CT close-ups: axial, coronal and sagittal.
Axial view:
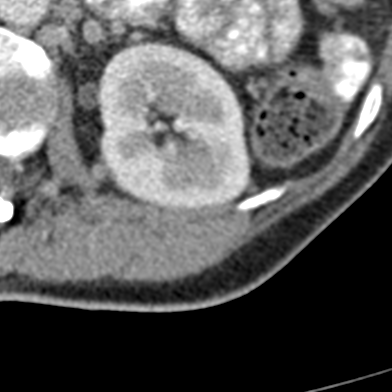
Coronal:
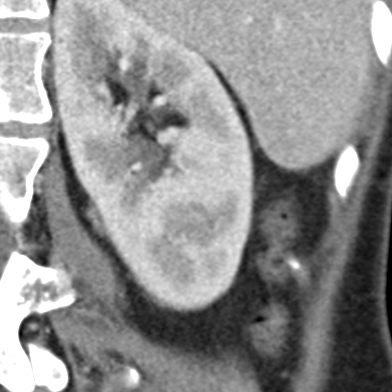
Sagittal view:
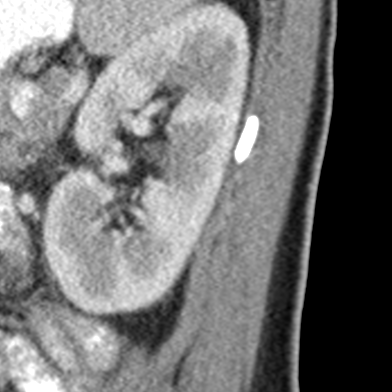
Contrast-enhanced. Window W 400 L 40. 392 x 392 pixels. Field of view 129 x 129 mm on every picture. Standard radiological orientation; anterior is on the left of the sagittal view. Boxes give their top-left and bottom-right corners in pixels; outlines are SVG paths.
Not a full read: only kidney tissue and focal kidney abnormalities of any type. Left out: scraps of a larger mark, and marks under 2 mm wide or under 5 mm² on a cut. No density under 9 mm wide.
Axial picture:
Left kidney tissue: outline M142 44H166L168 46H175L187 53L197 55L200 59L207 62L212 69H215L218 74L227 81L228 85L234 89L239 110L243 113V136L246 154L250 157L251 167L250 184L246 190L235 199L225 203L204 205L202 207H170L168 205L140 200L136 196L125 192L114 181L113 176L103 160L102 141L105 126L101 113V87L104 71L116 55L128 50L131 46H140Z.
No focal abnormality is marked in the left kidney on this image.
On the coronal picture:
Left kidney tissue: outline M58 0H119L128 11L137 14L145 19L151 26L195 50L216 74L236 108L244 125L252 152V224L233 280L225 292L207 305L192 309H180L162 303L154 297L134 276L115 248L103 226L101 213L91 203L86 190L79 181L71 159L65 130L59 119L56 96L54 76V12Z.
No focal abnormality is marked in the left kidney on this image.
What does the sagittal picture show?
Left kidney tissue: outline M210 3L224 4L242 20L246 29L250 49V60L242 108L238 118L233 145L223 177L219 184L215 204L194 246L190 258L184 265L172 287L164 296L153 304L129 313L95 315L84 312L73 304L61 291L46 262L44 220L52 192L69 172L81 166H87L100 176L102 206L107 226L113 230H130L137 228L139 225L140 208L144 201L148 184L162 171L165 148L170 139L169 127L176 106L183 97L184 90L182 85L177 82H169L159 88L152 100L144 103L138 110L126 117L116 127L114 141L111 144L105 145L101 149V153L98 157H88L77 143L75 127L78 111L92 91L98 77L114 59L131 49L138 41L144 39L149 32L167 25L174 19L196 8Z.
No focal abnormality is marked in the left kidney on this image.